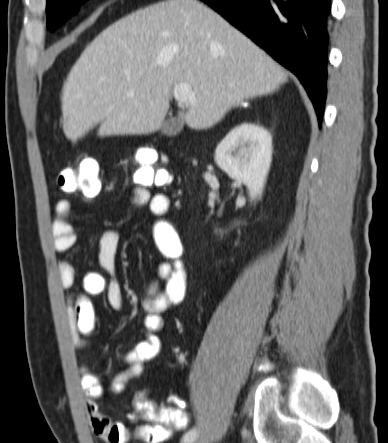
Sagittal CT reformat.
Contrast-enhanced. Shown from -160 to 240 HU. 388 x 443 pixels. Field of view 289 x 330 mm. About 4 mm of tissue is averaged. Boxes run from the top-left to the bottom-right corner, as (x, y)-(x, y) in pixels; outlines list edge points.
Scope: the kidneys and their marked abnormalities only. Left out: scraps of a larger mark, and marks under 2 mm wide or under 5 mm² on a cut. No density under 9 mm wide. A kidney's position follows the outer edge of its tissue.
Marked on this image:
Right kidney tissue: (214, 121)-(274, 198).
The right kidney shows no marked focal abnormality here.